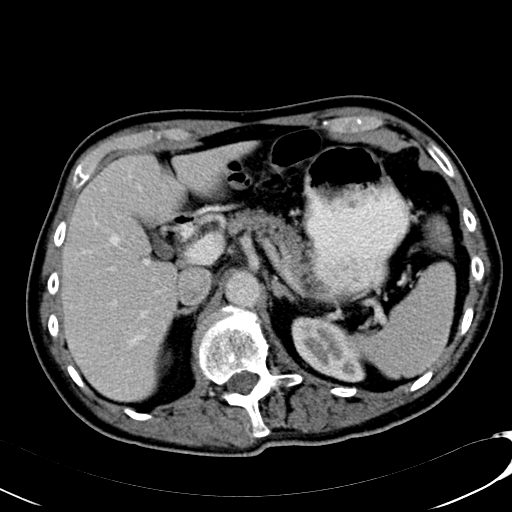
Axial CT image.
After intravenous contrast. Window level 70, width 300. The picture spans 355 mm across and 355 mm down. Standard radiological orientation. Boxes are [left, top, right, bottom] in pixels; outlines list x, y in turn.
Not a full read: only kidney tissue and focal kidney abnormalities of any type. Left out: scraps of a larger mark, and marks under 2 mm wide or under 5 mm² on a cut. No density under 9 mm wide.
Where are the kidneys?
This cut lies at the very end of the right kidney. The left renal parenchyma is at [291, 316, 366, 384], at the level of its upper third.
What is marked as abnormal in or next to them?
The left kidney shows no marked focal abnormality here.